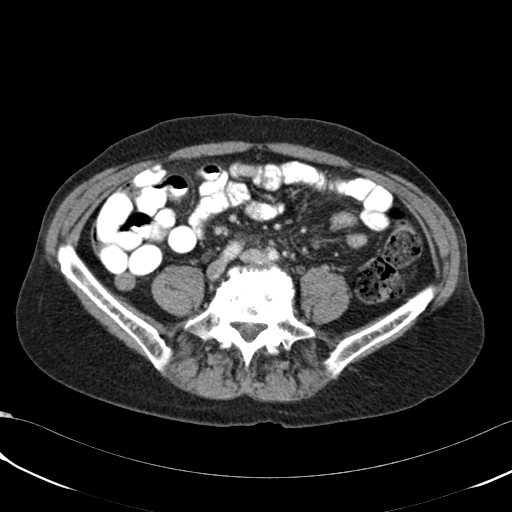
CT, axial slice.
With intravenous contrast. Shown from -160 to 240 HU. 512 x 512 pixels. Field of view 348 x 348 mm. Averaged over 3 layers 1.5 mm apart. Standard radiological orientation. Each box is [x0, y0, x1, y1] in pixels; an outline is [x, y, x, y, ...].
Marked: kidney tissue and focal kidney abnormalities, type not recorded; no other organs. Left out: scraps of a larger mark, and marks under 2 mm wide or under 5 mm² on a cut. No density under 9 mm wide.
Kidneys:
No kidney is on this slice, which lies about 3 cm below the level of the kidneys.